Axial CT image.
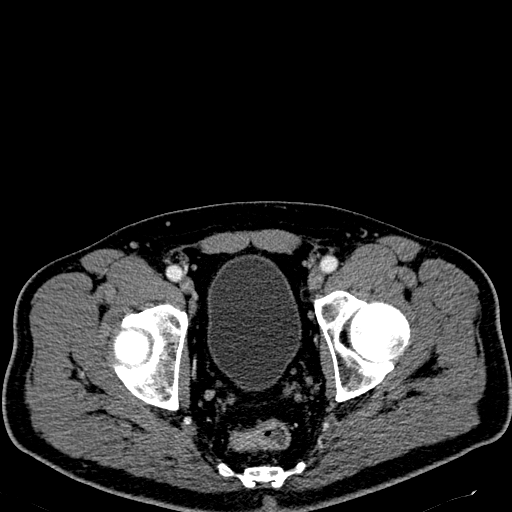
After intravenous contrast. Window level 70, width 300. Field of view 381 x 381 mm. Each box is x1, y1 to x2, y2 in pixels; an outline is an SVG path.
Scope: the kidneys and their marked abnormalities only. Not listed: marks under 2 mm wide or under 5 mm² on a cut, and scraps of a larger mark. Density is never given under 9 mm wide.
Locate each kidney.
The slice lies below the level of the kidneys, by roughly 18 cm; no kidney tissue is cut.
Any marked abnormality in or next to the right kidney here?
No.
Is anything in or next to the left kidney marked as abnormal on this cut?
No.